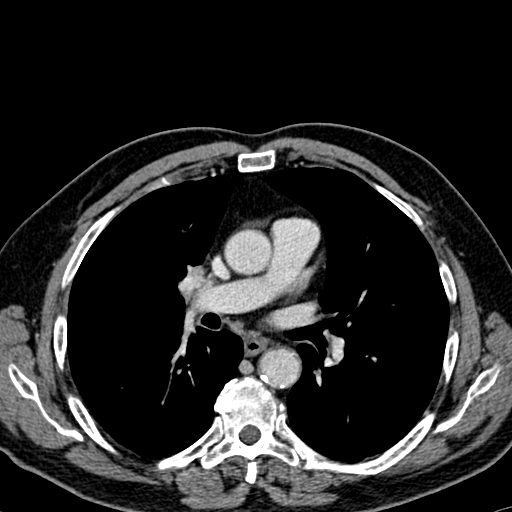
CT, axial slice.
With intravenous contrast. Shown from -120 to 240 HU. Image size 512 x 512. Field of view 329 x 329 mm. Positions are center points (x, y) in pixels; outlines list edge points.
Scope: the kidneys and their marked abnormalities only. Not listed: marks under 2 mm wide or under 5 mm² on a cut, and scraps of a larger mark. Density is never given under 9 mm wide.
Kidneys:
No kidney is on this slice, which lies roughly 12 cm above the level of the kidneys.